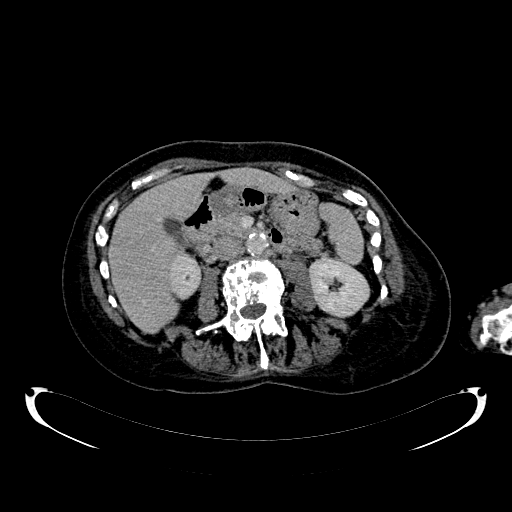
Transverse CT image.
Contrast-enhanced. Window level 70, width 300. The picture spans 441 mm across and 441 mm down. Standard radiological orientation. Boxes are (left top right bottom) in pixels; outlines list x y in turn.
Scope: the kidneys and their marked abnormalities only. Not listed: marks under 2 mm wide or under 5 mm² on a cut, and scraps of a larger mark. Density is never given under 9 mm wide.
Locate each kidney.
Right kidney (166 253 204 302). Left kidney tissue: (307 255 372 320).
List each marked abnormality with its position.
Abnormality of the right kidney, at (185 275 190 281); under 5 mm on this cut.